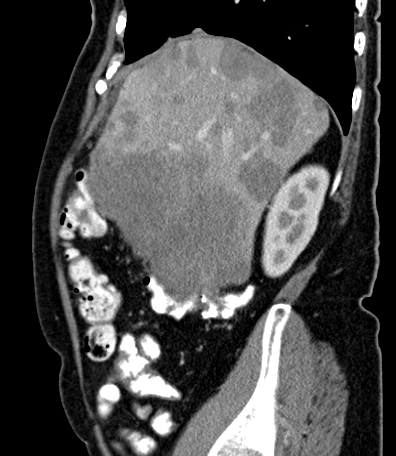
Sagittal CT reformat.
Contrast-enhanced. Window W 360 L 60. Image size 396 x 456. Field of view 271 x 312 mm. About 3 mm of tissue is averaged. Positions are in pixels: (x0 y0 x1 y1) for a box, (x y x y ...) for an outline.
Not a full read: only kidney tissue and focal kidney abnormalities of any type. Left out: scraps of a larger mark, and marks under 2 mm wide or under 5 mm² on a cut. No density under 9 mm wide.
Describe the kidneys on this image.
The right renal parenchyma is at (260 163 332 279).
No focal abnormality is recorded in the right kidney on this cut.